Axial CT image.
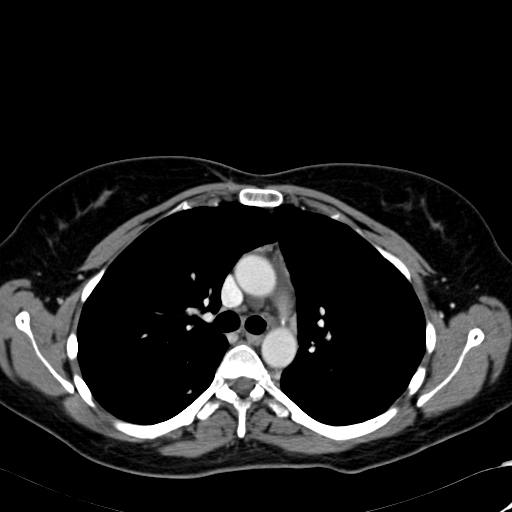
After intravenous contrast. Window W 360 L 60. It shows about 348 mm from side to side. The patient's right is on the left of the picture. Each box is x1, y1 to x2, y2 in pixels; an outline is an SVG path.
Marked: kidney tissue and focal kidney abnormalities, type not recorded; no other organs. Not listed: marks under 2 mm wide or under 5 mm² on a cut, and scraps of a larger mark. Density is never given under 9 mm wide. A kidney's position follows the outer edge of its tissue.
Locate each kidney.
This slice is roughly 16 cm above the level of the kidneys and shows no kidney.
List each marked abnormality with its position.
None.